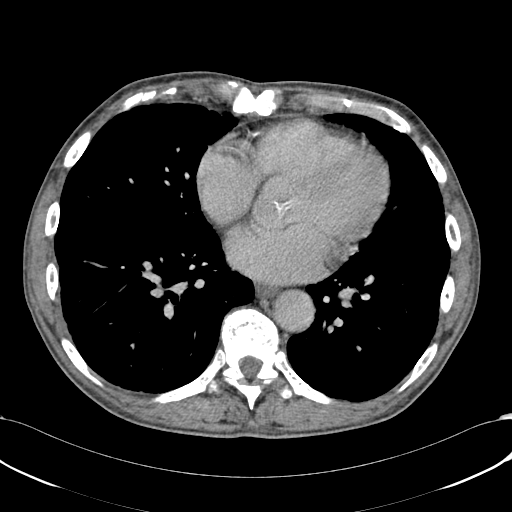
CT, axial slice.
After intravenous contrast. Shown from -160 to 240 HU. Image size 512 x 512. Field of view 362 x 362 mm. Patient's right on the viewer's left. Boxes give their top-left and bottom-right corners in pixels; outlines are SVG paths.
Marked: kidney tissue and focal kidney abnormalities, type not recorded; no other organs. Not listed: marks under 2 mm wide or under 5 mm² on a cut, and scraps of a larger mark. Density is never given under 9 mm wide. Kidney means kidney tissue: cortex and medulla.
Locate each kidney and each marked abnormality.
No kidney is on this slice, which lies roughly 9 cm above the level of the kidneys.